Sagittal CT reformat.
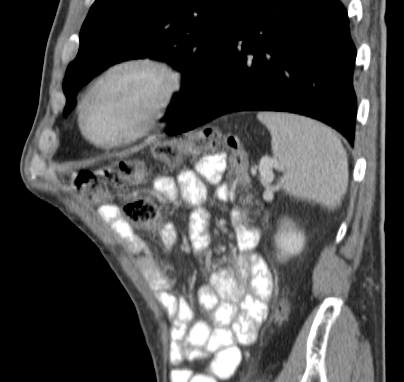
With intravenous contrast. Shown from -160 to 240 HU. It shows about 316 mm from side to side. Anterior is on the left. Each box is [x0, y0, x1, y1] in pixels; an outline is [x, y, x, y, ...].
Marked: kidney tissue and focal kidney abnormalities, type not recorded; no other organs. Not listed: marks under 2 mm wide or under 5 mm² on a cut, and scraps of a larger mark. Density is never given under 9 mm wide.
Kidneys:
Left kidney tissue: [273, 217, 307, 263].
No focal abnormality is marked in the left kidney on this image.